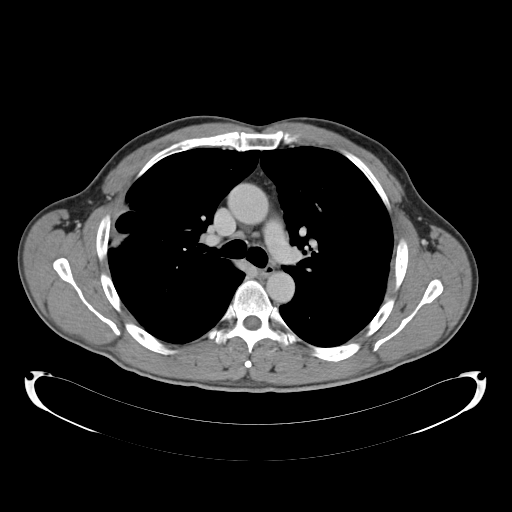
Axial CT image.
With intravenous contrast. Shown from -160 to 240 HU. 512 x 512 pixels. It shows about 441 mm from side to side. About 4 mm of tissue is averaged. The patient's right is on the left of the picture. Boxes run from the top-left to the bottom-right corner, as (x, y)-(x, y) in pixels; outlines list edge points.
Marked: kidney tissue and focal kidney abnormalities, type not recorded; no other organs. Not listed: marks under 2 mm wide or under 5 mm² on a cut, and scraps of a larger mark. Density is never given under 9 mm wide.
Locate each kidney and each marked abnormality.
No kidney is on this slice, which lies roughly 19 cm above the level of the kidneys.